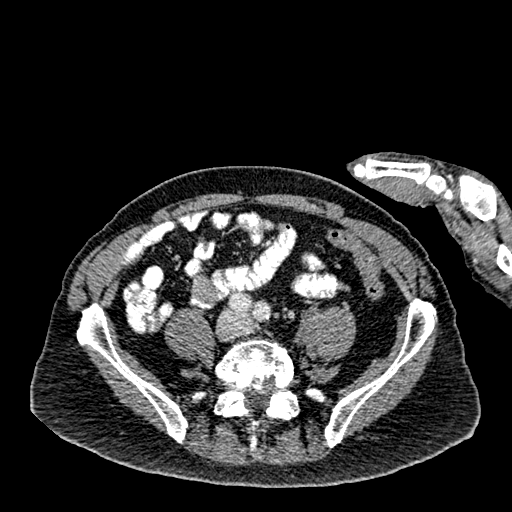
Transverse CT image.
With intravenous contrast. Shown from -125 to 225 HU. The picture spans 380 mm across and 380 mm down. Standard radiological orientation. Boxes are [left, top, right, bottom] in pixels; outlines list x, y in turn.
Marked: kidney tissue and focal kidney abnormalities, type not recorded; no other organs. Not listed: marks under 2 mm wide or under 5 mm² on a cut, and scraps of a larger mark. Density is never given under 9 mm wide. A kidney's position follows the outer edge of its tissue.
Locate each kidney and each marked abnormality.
No kidney is on this slice, which lies roughly 3 cm below the level of the kidney.